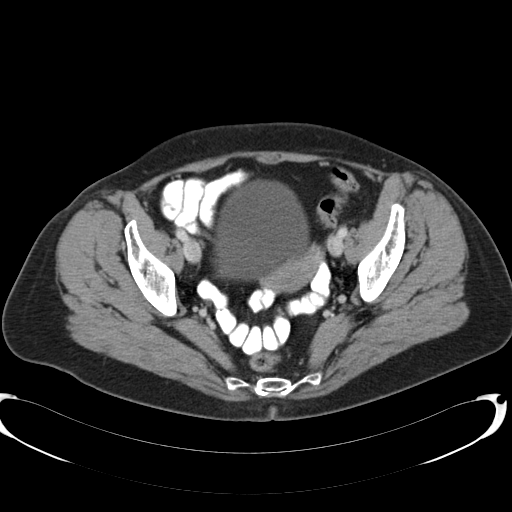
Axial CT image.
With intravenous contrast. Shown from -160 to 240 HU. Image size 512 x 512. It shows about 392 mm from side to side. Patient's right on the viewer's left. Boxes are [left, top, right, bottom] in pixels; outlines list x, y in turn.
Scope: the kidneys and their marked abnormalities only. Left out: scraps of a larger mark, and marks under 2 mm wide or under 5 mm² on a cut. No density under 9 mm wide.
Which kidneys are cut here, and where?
The slice lies below the level of the kidneys, by about 12 cm; no kidney tissue is cut.
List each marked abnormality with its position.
None.